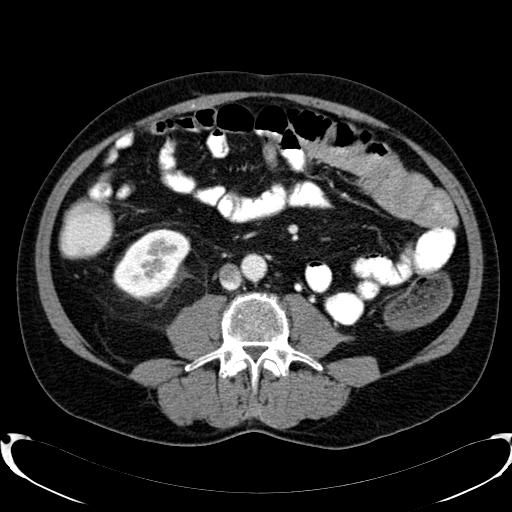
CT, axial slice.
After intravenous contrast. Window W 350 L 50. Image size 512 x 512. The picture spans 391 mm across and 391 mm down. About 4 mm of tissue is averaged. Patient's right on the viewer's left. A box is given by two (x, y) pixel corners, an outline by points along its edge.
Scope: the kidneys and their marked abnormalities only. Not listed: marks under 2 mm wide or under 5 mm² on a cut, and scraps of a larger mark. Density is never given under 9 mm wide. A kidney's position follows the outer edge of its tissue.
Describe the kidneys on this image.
Right kidney tissue: outline (161, 229) (173, 230) (174, 232) (183, 234) (189, 240) (190, 251) (183, 259) (183, 261) (179, 264) (177, 274) (175, 275) (173, 282) (164, 291) (159, 292) (157, 295) (151, 297) (144, 297) (143, 299) (140, 299) (139, 297) (132, 296) (129, 293) (123, 291) (119, 287) (117, 281) (115, 280) (115, 271) (117, 270) (117, 267) (119, 263) (122, 261) (127, 250) (135, 242) (140, 240) (147, 234); the slice crosses its lower pole. The left kidney is not seen on this cut.